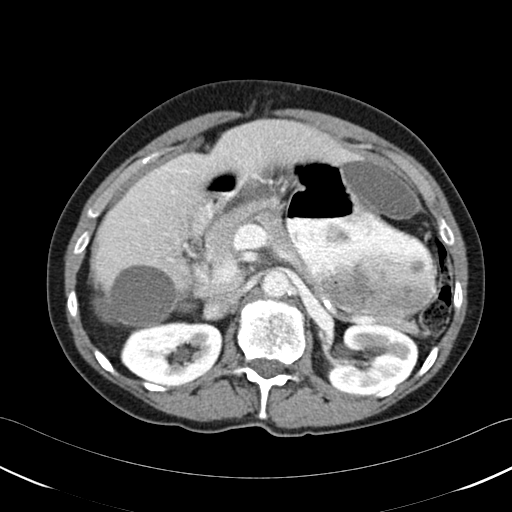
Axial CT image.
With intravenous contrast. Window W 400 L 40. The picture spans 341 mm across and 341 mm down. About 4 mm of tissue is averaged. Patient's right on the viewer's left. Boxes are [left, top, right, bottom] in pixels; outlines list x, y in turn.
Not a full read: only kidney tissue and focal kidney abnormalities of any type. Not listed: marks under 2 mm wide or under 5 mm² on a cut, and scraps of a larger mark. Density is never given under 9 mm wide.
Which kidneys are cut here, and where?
The right renal parenchyma is at [121, 322, 224, 387]. Left kidney tissue: [327, 323, 420, 397], at the level of its interpolar region.
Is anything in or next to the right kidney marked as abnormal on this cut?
No. No focal lesion is recorded in the right kidney on this cut.
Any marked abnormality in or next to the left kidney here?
No. No focal abnormality is marked in the left kidney on this image.